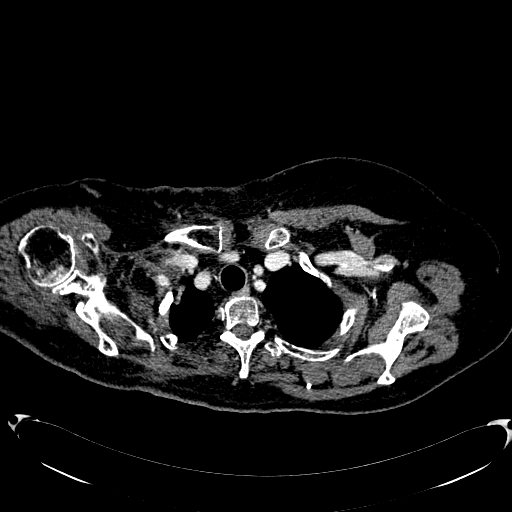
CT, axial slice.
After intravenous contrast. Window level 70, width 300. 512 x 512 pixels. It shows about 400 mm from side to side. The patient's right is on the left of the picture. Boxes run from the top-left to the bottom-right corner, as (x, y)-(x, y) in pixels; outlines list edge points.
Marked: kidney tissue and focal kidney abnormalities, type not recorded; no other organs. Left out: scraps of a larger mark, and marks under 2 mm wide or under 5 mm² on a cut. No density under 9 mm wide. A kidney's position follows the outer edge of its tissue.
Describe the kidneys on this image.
No kidney is on this slice, which lies about 23 cm above the level of the kidneys.